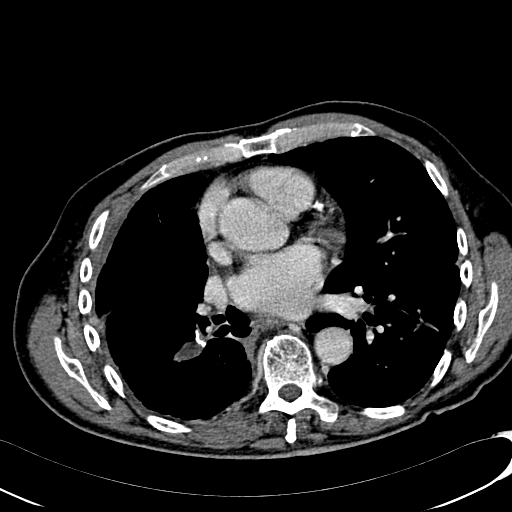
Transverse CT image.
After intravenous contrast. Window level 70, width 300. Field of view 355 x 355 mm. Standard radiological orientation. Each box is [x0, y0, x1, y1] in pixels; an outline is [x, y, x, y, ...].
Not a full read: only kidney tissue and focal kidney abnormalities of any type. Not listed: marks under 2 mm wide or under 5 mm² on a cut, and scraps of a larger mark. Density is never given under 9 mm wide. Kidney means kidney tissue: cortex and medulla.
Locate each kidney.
No kidney is on this slice, which lies roughly 11 cm above the level of the kidneys.
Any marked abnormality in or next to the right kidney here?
No.
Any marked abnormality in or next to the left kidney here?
No.